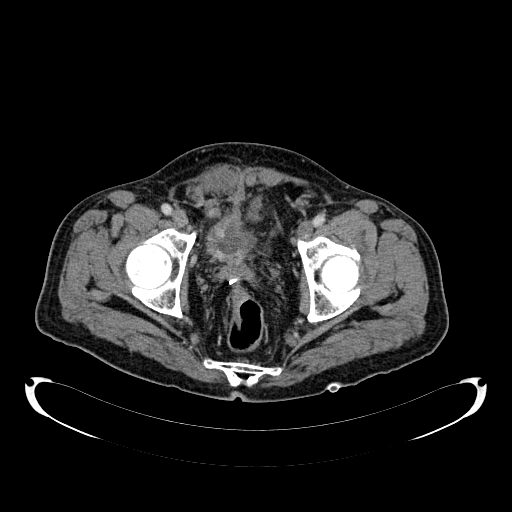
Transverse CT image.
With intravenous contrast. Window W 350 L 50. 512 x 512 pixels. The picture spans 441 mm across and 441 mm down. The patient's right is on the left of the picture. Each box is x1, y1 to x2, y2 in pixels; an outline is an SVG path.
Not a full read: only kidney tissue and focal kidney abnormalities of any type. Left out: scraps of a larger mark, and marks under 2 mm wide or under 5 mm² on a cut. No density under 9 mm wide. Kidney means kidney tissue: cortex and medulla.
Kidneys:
This slice is roughly 10 cm below the level of the kidneys and shows no kidney.